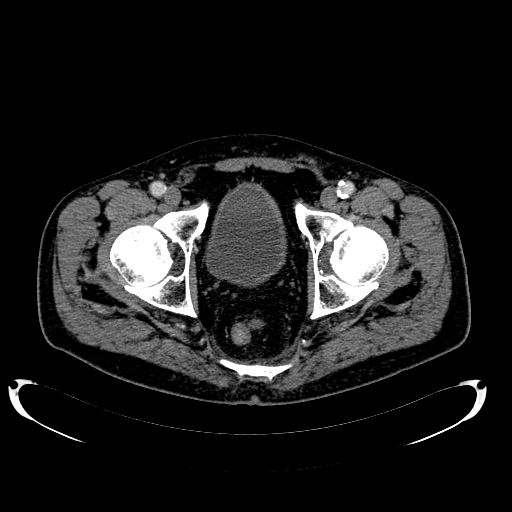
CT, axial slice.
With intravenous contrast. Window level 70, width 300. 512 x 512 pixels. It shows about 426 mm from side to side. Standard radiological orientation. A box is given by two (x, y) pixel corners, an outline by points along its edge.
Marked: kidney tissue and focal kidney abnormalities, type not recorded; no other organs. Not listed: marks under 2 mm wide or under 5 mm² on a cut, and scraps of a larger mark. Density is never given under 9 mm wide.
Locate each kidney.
This slice is about 15 cm below the level of the kidneys and shows no kidney.
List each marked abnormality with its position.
None.